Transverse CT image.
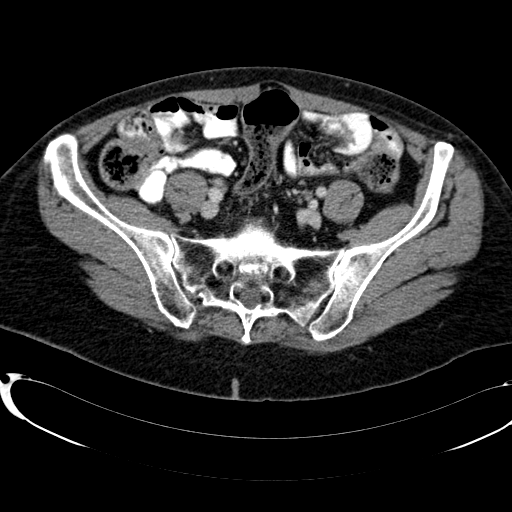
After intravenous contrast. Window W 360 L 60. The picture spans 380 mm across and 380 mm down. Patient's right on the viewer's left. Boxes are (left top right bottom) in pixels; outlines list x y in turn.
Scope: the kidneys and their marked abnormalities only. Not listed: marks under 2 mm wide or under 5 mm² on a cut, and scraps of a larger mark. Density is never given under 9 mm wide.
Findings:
The slice lies below the level of the kidneys, by about 4 cm; no kidney tissue is cut.